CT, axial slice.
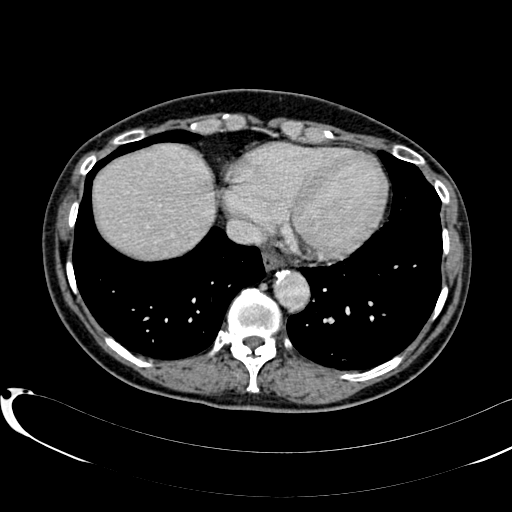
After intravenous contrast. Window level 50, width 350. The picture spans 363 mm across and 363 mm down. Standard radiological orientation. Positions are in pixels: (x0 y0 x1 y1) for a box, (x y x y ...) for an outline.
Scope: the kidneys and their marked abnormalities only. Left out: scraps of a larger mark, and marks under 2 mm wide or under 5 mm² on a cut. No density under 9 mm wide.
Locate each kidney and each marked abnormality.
This slice is about 6 cm above the level of the kidneys and shows no kidney.